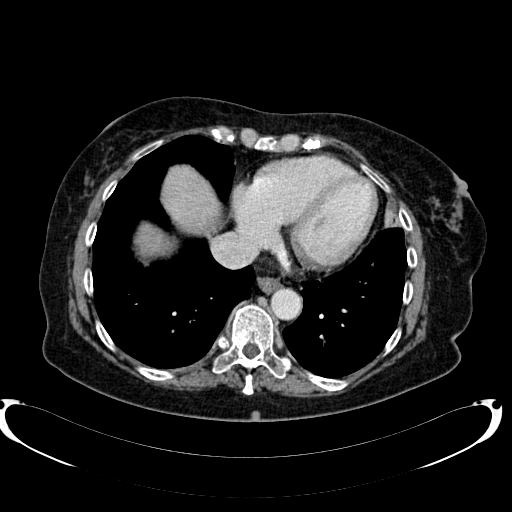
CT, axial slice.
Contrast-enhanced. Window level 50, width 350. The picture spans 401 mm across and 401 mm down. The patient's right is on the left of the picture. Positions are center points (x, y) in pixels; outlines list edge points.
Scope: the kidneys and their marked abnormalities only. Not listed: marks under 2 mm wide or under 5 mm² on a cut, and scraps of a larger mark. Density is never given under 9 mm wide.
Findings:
This slice is about 6 cm above the level of the kidneys and shows no kidney.